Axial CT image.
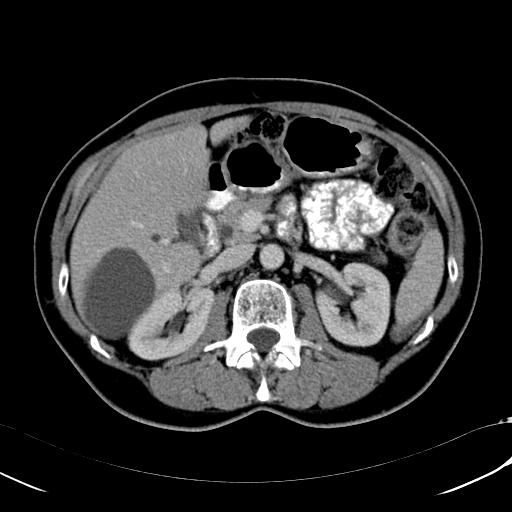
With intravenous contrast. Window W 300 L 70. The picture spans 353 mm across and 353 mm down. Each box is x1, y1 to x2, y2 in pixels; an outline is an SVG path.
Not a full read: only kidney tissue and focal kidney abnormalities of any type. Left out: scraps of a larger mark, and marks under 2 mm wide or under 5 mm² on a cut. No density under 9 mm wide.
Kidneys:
The right renal parenchyma is at x1=127 y1=287 x2=216 y2=362. Left kidney tissue: x1=314 y1=262 x2=392 y2=348; the slice crosses its middle third.
No abnormality is recorded in either kidney on this cut.